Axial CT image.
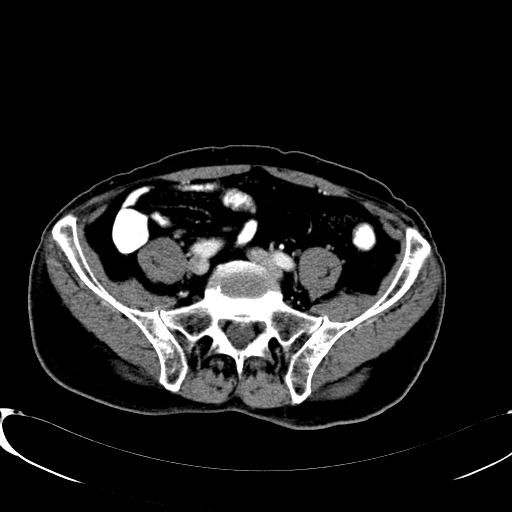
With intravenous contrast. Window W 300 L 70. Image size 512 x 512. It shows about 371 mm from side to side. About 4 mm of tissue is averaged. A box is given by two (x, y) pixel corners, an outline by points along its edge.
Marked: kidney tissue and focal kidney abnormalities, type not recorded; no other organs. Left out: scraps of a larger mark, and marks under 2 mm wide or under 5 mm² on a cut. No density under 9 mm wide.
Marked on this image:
The slice lies below the level of the kidneys, by roughly 9 cm; no kidney tissue is cut.